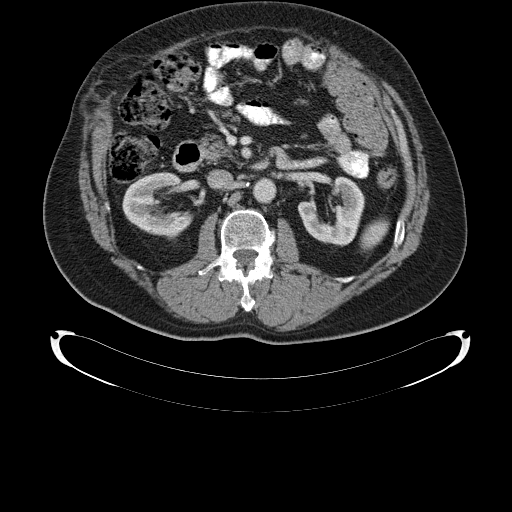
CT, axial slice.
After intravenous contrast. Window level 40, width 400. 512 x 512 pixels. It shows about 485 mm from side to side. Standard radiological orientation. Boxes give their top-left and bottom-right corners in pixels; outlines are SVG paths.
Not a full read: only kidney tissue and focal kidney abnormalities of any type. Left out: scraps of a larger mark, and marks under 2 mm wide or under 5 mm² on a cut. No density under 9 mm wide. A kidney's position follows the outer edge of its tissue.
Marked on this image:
Right kidney tissue: outline M156 173H170L176 176L178 179L182 180L178 182L181 184H171L158 189L153 195V203L150 207V212L154 215L168 214L173 212L181 214L191 213L193 216L190 225L184 231L172 238H167L163 235L150 233L141 229L128 219L123 209L124 197L130 186L135 183L138 179Z, cut through its mid portion. Left kidney tissue: outline M337 177H345L354 182L361 190L364 197V207L360 217L355 238L352 242L346 245L325 243L314 238L306 230L298 210L300 203L302 202H310L312 204H315L317 207V216L319 221L326 225L334 226L337 221L336 208L338 206L342 207L344 205L342 197L334 192L335 179Z, cut through its mid portion.
No focal abnormality is recorded in the left kidney on this cut.